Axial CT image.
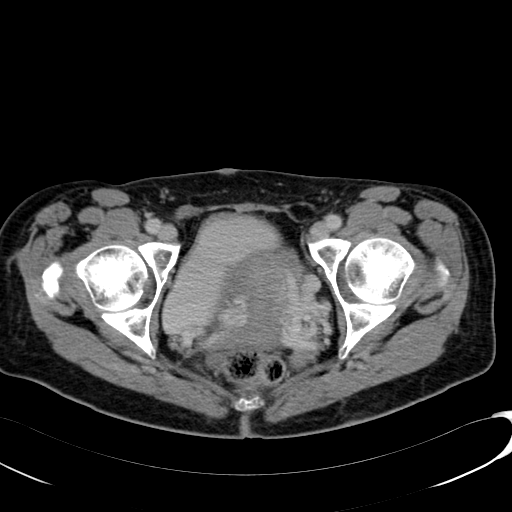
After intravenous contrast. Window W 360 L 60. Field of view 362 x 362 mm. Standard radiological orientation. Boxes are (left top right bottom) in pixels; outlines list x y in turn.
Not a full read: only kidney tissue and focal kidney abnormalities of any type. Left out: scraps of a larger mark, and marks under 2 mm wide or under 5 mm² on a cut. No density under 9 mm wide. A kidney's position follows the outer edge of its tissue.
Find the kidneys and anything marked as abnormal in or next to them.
No kidney is on this slice, which lies roughly 19 cm below the level of the kidneys.